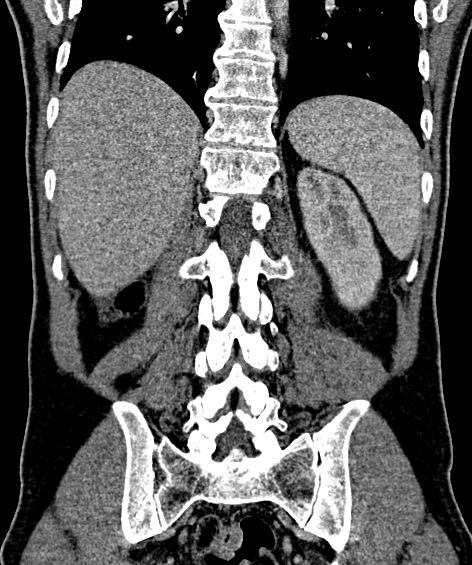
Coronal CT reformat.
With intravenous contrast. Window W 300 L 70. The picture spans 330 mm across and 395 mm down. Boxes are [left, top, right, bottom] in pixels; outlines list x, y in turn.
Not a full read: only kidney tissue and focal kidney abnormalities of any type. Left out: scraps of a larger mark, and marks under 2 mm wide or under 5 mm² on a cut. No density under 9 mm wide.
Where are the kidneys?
No right kidney on this image. Left kidney tissue: [296, 165, 384, 312].
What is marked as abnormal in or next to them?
The left kidney shows no marked abnormality here.